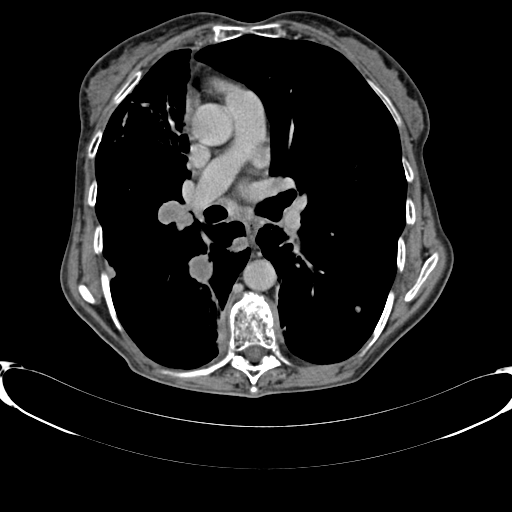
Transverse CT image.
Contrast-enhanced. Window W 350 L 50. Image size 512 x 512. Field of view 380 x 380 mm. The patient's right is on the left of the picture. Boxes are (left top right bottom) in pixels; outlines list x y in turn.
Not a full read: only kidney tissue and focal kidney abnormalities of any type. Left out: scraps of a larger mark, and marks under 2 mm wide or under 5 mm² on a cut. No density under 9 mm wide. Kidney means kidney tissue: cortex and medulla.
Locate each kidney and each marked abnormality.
The slice lies above the level of the kidneys, by about 9 cm; no kidney tissue is cut.